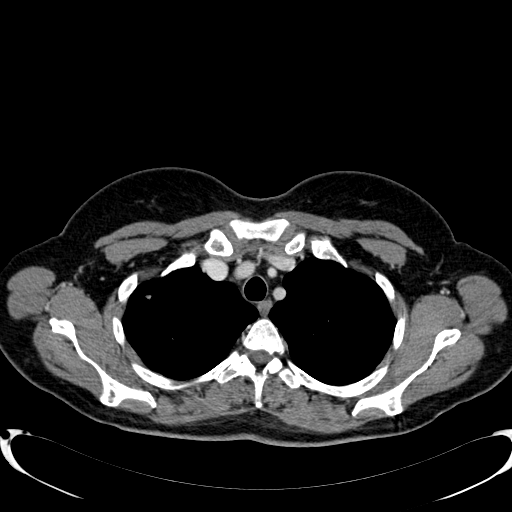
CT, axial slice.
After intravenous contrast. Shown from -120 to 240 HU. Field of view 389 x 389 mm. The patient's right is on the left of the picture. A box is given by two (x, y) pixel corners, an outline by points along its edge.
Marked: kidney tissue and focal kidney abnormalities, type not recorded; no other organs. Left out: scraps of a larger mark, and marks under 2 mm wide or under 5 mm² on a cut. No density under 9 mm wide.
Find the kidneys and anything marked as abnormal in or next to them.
This slice is roughly 21 cm above the level of the kidneys and shows no kidney.